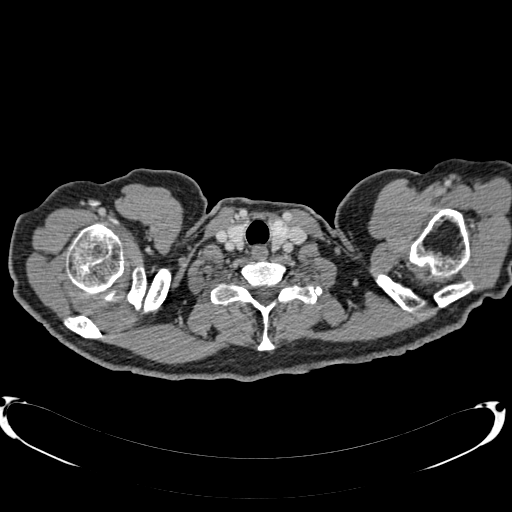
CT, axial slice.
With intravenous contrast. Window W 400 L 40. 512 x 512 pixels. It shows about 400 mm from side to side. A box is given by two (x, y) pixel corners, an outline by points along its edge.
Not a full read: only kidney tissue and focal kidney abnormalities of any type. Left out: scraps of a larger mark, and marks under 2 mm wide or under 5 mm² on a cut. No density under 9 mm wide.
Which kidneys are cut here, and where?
The slice lies above the level of the kidneys, by roughly 25 cm; no kidney tissue is cut.
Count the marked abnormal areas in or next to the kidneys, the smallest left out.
None.